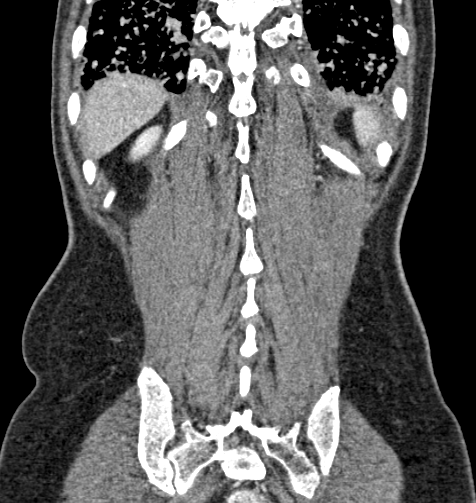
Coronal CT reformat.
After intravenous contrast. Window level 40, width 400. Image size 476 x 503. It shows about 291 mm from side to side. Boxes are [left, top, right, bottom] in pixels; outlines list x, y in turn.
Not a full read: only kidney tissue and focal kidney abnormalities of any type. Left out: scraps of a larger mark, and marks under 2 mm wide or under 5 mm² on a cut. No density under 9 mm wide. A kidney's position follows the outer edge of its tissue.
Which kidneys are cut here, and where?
The right renal parenchyma is at [128, 125, 164, 162]. The left kidney is not seen on this cut.
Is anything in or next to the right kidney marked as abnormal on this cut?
No. The right kidney shows no marked lesion here.
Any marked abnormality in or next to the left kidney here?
No.